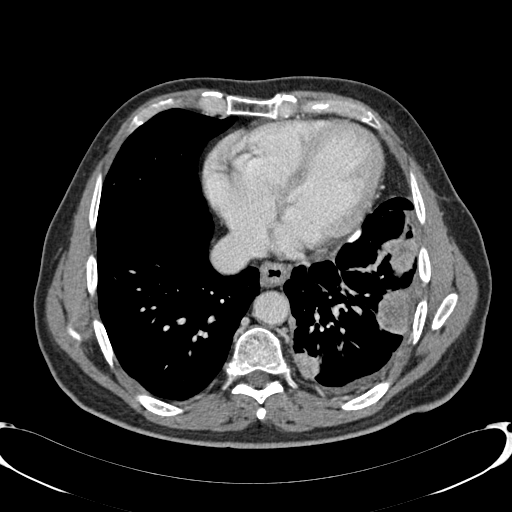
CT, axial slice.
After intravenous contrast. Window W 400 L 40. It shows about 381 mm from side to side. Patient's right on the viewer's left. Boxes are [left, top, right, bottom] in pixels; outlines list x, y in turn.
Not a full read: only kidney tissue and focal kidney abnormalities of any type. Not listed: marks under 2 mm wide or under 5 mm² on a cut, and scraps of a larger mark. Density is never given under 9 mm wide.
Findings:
This slice is roughly 10 cm above the level of the kidneys and shows no kidney.